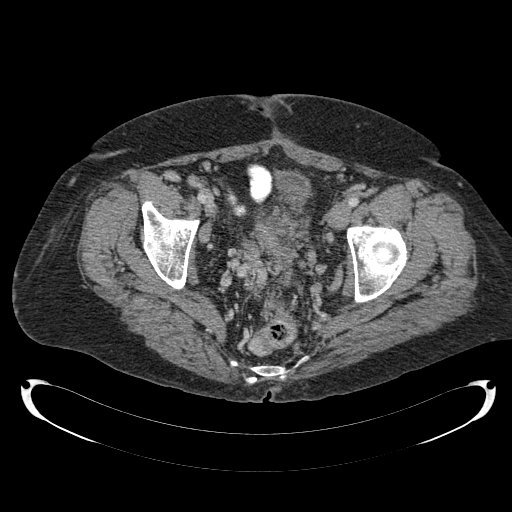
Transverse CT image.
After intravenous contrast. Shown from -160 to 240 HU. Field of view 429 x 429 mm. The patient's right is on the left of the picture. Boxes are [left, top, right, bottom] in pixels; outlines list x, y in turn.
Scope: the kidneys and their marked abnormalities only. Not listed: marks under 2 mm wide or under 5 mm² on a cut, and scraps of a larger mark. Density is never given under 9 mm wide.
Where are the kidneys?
The slice lies below the level of the kidney, by roughly 14 cm; no kidney tissue is cut.
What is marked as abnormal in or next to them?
None.